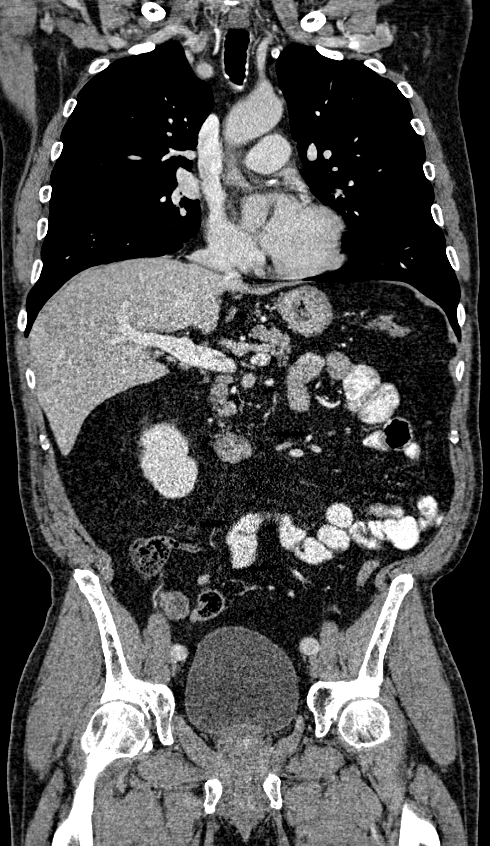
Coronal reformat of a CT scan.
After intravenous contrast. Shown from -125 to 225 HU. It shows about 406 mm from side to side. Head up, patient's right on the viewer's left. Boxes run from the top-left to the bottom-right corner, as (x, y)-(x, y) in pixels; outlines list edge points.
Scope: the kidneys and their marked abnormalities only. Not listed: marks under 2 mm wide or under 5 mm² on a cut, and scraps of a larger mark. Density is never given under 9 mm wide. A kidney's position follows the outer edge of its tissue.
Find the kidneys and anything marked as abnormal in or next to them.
Right kidney tissue: outline (152, 429) (172, 429) (176, 431) (185, 443) (188, 452) (186, 455) (189, 458) (191, 458) (196, 464) (198, 473) (193, 487) (189, 492) (182, 496) (168, 497) (161, 494) (155, 490) (154, 486) (144, 473) (142, 467) (144, 442) (146, 432). No left kidney on this image.
No focal abnormality is marked in the right kidney on this image.